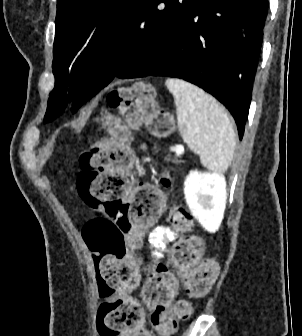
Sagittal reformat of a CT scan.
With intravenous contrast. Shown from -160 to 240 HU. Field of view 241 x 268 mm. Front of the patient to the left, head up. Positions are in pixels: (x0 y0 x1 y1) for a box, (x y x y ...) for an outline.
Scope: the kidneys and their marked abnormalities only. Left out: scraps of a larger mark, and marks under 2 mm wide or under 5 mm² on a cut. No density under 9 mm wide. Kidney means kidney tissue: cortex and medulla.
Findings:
Left kidney tissue: (182 169 228 233).
The left kidney shows no marked focal lesion here.